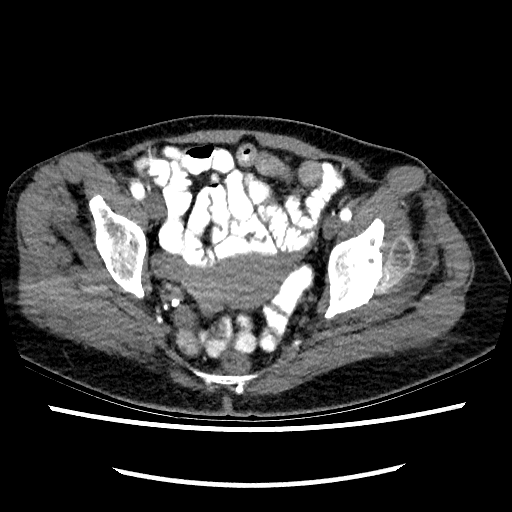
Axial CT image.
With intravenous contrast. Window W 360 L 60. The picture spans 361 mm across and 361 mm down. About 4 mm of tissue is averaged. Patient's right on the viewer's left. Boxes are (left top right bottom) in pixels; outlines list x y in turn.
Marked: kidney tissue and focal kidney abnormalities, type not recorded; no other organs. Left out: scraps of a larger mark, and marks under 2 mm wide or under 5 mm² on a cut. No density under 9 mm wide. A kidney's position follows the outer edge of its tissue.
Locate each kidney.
The slice lies below the level of the kidneys, by about 11 cm; no kidney tissue is cut.
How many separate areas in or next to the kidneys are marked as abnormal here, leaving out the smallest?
None.